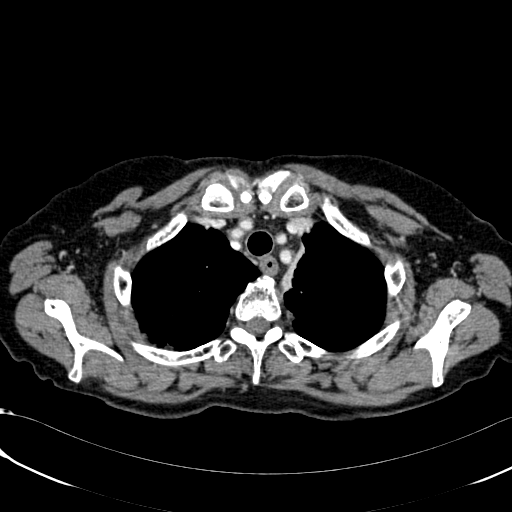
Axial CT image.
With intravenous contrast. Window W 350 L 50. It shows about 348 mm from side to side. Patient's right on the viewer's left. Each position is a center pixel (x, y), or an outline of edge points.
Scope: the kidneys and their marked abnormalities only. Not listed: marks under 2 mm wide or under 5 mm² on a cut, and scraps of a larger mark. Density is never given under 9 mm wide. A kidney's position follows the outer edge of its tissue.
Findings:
This slice is roughly 24 cm above the level of the kidneys and shows no kidney.